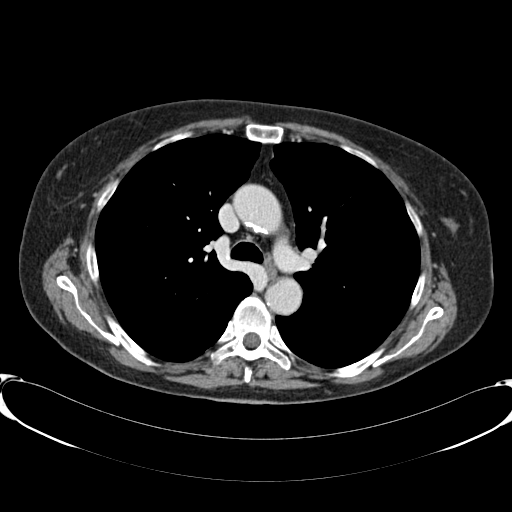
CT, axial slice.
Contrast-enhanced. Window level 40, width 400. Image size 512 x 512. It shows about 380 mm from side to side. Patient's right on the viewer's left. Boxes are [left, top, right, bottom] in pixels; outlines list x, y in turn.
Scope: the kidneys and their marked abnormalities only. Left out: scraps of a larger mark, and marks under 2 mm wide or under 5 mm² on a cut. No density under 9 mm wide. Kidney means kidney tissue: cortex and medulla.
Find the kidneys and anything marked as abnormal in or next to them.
This slice is about 21 cm above the level of the kidney and shows no kidney.